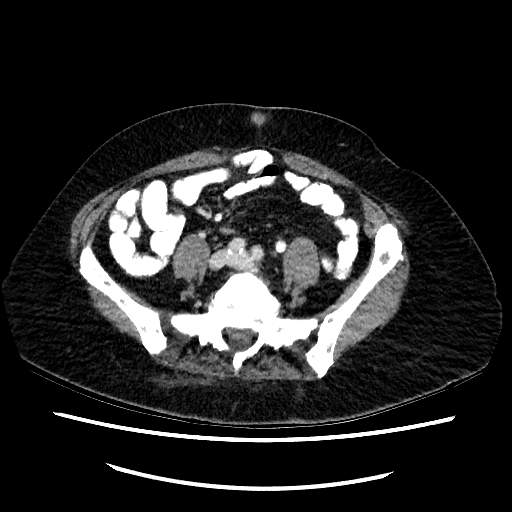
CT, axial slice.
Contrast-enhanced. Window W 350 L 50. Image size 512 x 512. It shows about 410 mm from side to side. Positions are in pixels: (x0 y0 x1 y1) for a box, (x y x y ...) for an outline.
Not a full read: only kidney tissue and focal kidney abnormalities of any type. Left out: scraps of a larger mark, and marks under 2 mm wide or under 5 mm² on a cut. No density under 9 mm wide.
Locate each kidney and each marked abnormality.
No kidney is on this slice, which lies less than 3 cm below the level of the kidneys.